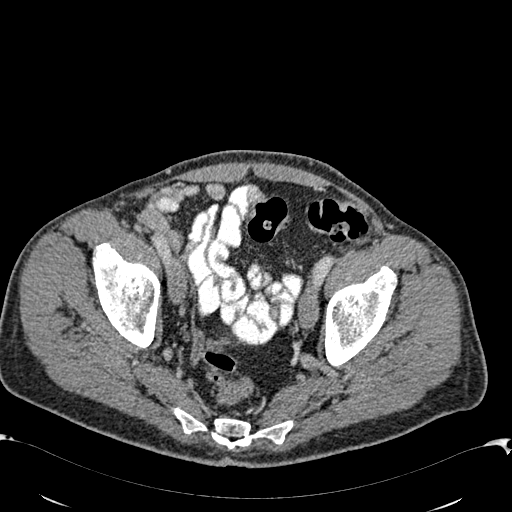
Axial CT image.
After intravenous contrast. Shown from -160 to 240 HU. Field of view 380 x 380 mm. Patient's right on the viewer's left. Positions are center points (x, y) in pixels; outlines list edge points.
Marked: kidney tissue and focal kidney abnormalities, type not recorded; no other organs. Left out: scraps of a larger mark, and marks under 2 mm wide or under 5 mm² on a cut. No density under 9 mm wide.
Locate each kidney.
This slice is roughly 6 cm below the level of the kidneys and shows no kidney.
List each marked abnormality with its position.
None.